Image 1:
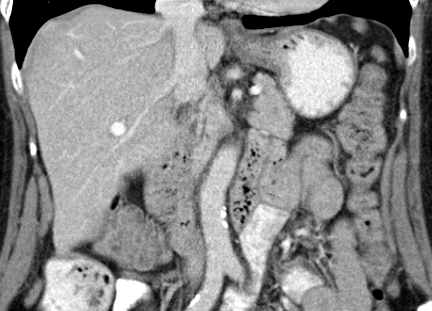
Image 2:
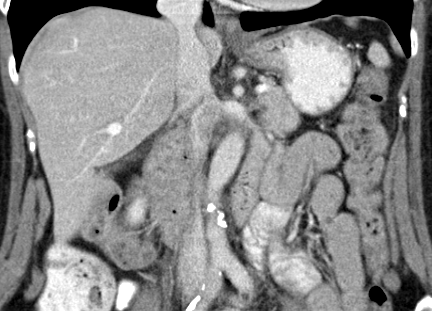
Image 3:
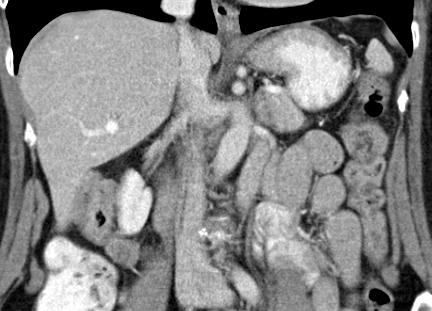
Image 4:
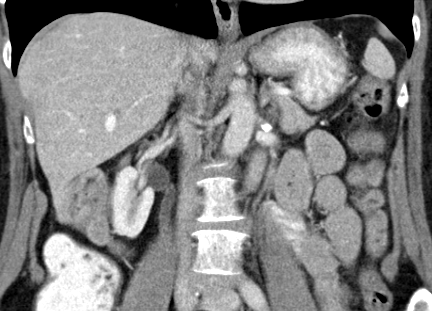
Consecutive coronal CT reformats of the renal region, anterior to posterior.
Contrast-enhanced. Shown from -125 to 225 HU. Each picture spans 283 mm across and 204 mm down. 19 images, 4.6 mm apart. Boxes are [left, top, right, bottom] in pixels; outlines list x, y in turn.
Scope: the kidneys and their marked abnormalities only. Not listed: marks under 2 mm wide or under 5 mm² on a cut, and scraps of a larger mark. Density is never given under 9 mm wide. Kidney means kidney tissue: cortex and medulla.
The right kidney comes into view on image 2. Image 3: right kidney [116, 167, 154, 235]. No focal abnormality is marked on images 1 to 4.
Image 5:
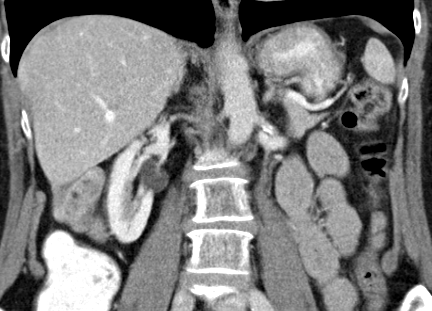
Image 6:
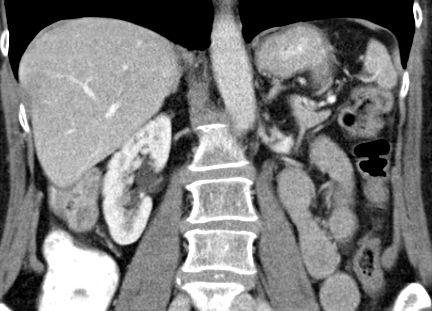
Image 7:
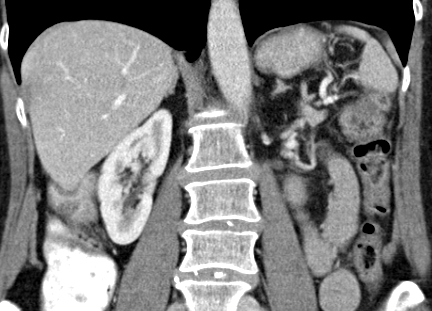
On image 6, right kidney [100, 112, 174, 247]. No focal abnormality is marked on images 5 to 7.
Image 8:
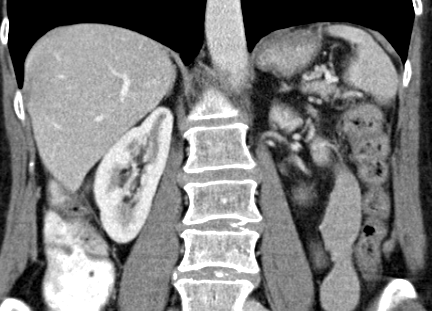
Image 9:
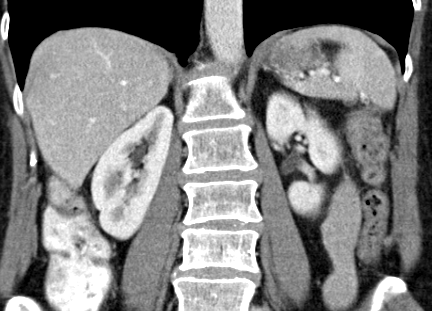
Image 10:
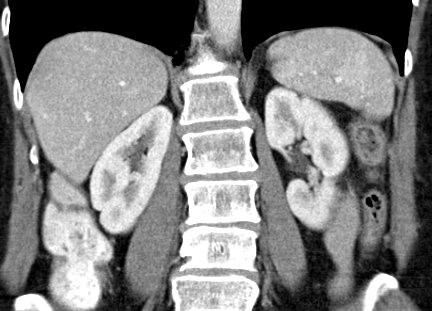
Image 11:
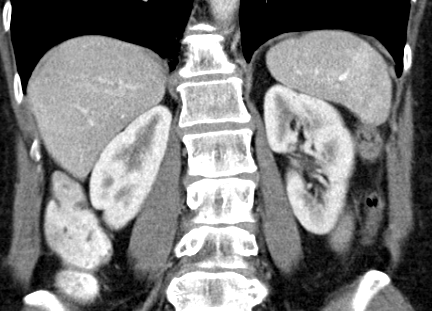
The left kidney comes into view on image 8. Image 10: right kidney [88, 103, 175, 236] and left kidney [263, 86, 351, 230]. Images 8 to 11: no focal abnormality recorded.
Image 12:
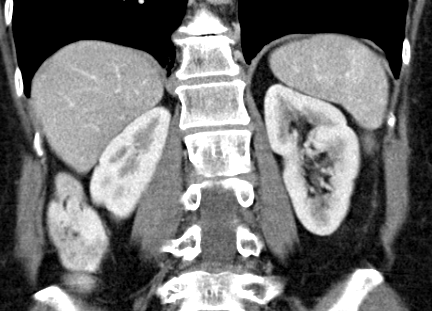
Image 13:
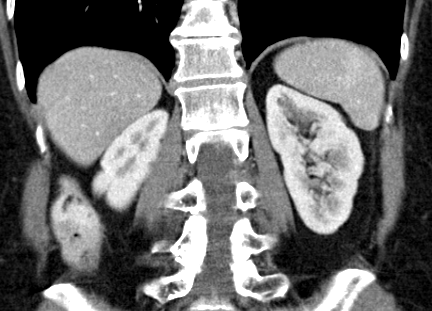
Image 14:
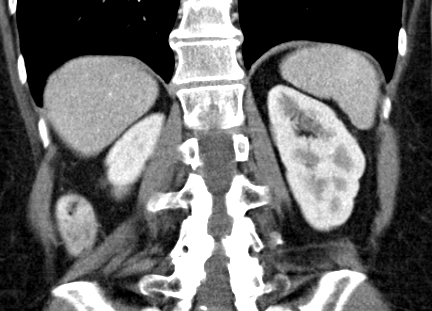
On image 12, right kidney [88, 103, 173, 225] and left kidney [262, 82, 361, 238]. Images 12 to 14: no focal abnormality recorded.
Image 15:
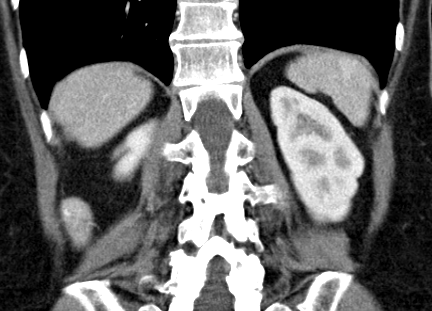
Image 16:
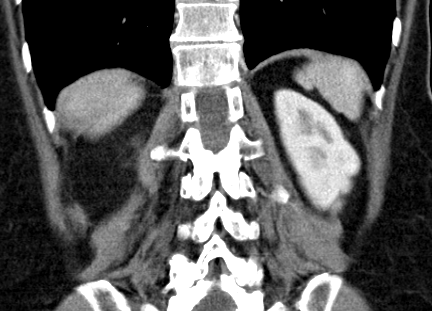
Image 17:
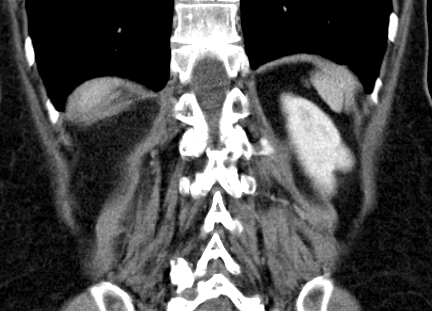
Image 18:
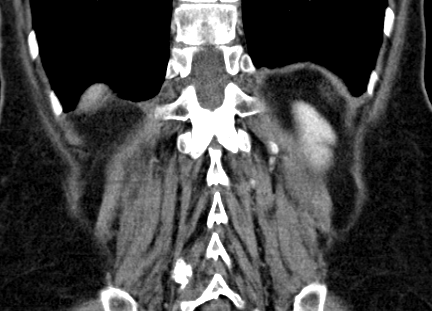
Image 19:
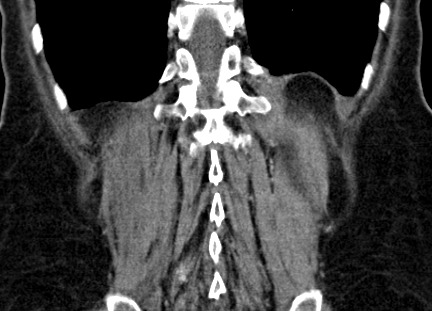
Image 17: left kidney [280, 93, 354, 194]. Images 15 to 19: no focal abnormality recorded. Right kidney: last seen on image 15. The left kidney ends on image 18.
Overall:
Right kidney: about 10 cm long, about 110 mL of kidney tissue, no marked focal abnormalities.
The left kidney measures about 10.5 cm from pole to pole (tissue volume about 120 mL), with no marked focal abnormalities.